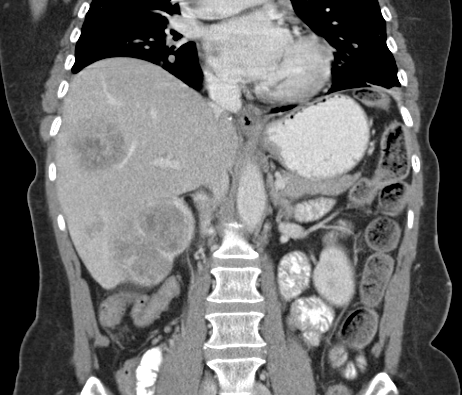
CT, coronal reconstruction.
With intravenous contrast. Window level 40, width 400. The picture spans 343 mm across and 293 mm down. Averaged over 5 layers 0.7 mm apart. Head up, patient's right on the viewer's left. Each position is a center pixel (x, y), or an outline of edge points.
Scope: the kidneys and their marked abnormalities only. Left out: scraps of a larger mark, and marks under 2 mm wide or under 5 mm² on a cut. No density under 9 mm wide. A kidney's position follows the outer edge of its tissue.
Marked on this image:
The right kidney is not seen on this cut. Left kidney tissue: outline (331, 243) (341, 246) (347, 253) (351, 263) (353, 277) (355, 280) (355, 292) (353, 294) (352, 299) (347, 305) (343, 307) (335, 307) (331, 305) (321, 297) (314, 286) (314, 271) (320, 257) (320, 253) (326, 246).
No focal abnormality is marked in the left kidney on this image.